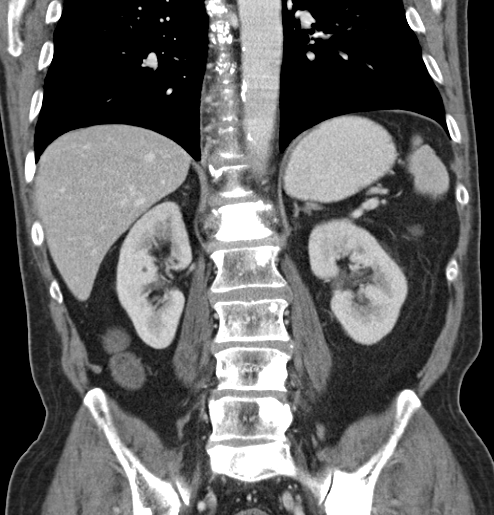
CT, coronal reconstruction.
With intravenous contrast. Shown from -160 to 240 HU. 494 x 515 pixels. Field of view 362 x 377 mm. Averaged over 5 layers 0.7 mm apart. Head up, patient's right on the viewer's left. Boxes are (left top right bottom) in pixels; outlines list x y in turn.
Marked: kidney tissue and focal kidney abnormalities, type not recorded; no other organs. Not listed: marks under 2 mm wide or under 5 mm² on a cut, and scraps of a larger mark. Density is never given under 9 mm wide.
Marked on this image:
The right renal parenchyma is at (115 200 194 351). Left kidney tissue: (307 217 410 346).
No focal abnormality is marked in either kidney on this image.